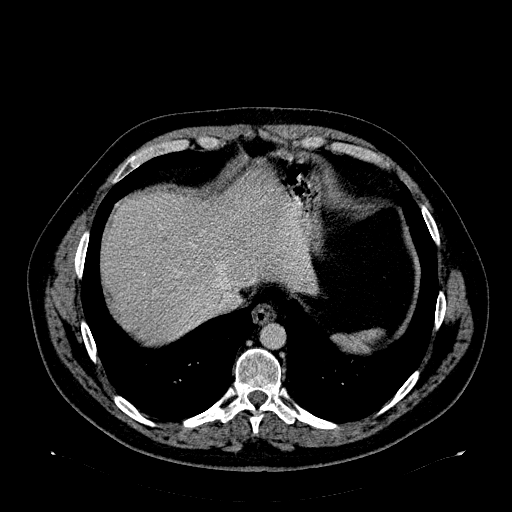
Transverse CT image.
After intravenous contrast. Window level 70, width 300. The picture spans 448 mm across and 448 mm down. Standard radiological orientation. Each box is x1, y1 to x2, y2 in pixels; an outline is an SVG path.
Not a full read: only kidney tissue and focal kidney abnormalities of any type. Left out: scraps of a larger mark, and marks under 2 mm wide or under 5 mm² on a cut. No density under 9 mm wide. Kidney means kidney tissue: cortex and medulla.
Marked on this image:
The slice lies above the level of the kidneys, by about 6 cm; no kidney tissue is cut.